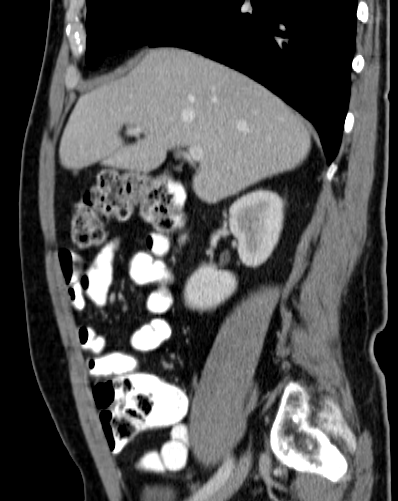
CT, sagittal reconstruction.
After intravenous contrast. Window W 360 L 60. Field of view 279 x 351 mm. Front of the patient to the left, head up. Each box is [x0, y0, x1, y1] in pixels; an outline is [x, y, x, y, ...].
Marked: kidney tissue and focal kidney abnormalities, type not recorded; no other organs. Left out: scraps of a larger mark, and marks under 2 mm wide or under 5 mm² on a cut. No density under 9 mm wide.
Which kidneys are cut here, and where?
Right kidney tissue: in two parts, outline [204, 263, 232, 272, 236, 279, 236, 288, 227, 299, 216, 307, 211, 308, 205, 312, 197, 312, 187, 305, 184, 298, 184, 289, 187, 281, 193, 272] and outline [257, 188, 267, 188, 281, 198, 284, 202, 284, 218, 279, 239, 270, 256, 264, 263, 254, 268, 243, 265, 240, 261, 237, 242, 230, 231, 230, 208, 234, 201, 246, 194, 249, 194].
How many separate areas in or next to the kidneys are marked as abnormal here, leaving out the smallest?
None.
The right kidney shows no marked focal abnormality here.